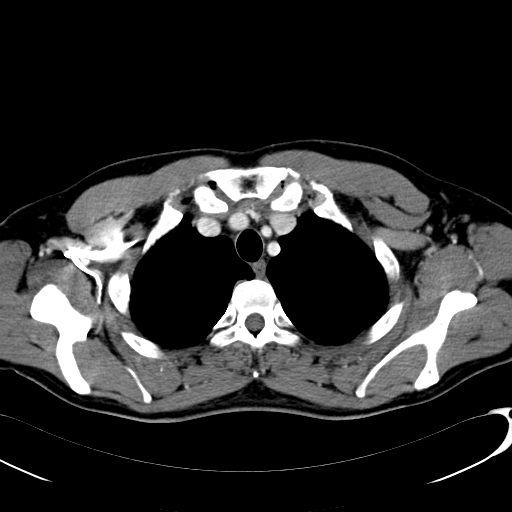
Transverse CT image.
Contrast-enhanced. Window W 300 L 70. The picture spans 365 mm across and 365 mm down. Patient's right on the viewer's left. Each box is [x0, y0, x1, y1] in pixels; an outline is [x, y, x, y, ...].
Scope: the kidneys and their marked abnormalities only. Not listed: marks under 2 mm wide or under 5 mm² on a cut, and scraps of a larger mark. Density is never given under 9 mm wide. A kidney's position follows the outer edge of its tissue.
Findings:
The slice lies above the level of the kidneys, by roughly 25 cm; no kidney tissue is cut.